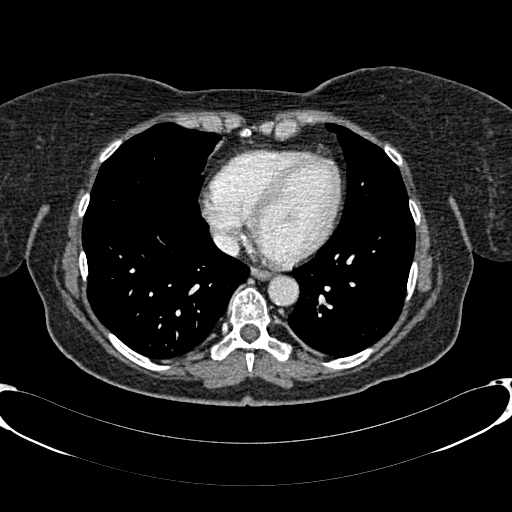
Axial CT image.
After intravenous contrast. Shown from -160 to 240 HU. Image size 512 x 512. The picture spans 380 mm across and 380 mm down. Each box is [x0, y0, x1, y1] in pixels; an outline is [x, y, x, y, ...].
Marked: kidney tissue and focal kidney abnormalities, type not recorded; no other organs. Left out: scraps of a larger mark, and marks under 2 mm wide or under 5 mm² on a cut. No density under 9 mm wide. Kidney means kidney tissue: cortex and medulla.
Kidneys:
This slice is roughly 9 cm above the level of the kidney and shows no kidney.